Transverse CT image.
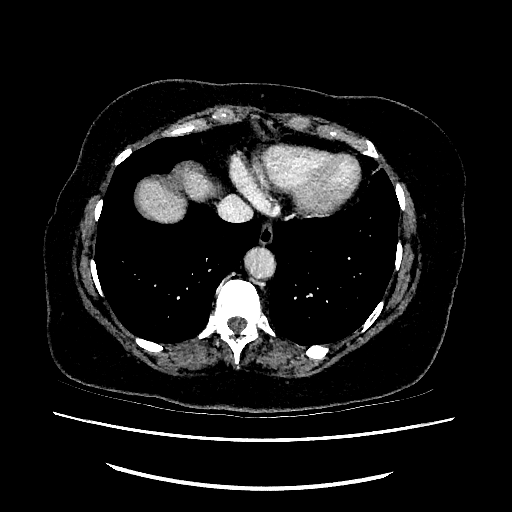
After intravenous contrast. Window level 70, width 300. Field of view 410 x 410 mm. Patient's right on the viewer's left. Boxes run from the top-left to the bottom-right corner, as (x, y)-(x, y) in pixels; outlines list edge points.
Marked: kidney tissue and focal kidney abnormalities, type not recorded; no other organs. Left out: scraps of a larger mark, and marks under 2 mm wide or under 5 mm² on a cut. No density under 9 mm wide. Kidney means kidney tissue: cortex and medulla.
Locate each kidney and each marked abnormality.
This slice is roughly 5 cm above the level of the kidneys and shows no kidney.